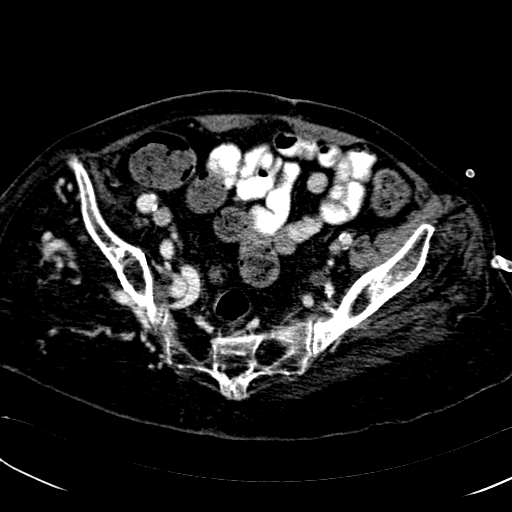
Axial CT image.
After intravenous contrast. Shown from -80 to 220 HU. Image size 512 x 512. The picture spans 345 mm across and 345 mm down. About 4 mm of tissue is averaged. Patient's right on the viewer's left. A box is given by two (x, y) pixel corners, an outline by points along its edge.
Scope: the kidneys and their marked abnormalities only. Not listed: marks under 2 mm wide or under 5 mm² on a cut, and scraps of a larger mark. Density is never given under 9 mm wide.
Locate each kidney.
No kidney is on this slice, which lies roughly 12 cm below the level of the kidney.
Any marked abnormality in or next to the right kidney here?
No.
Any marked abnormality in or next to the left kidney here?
No.